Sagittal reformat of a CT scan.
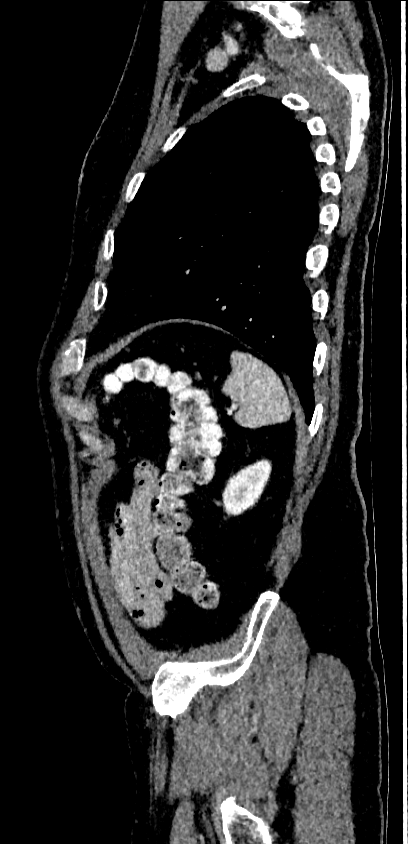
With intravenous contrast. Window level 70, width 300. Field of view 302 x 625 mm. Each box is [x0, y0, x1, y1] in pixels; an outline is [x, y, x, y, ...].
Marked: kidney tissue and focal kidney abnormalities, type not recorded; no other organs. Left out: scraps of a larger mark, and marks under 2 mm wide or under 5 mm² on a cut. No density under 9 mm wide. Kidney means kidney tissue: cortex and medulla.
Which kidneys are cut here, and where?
Left kidney tissue: [221, 458, 272, 517].
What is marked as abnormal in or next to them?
The left kidney shows no marked focal lesion here.